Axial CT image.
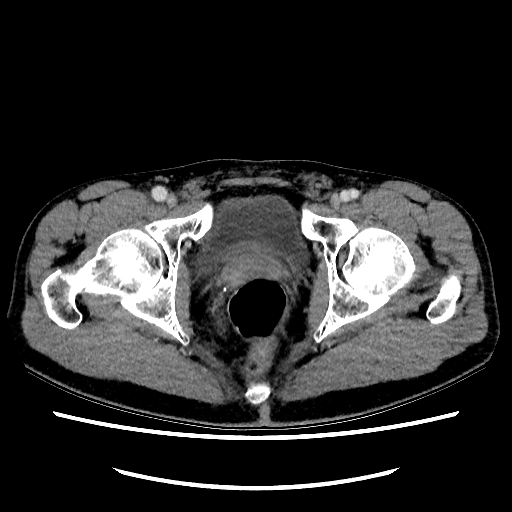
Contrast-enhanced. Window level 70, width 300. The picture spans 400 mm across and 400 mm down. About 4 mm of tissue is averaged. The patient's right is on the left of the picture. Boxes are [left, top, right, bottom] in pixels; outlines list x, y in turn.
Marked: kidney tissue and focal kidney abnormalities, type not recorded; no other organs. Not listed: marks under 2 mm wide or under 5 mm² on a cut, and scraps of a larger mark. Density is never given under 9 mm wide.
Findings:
No kidney is on this slice, which lies roughly 20 cm below the level of the kidneys.